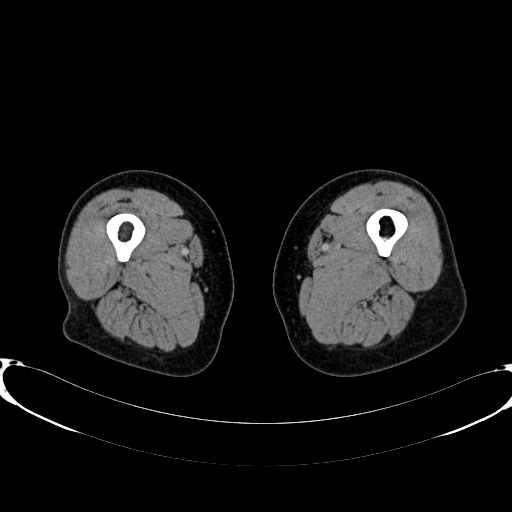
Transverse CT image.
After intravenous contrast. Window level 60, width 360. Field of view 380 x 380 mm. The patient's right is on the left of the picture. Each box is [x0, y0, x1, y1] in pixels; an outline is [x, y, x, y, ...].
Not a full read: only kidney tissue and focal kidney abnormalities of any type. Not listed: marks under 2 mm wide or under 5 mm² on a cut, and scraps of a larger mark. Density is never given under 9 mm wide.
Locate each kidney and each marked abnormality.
The slice lies below the level of the kidneys, by roughly 35 cm; no kidney tissue is cut.